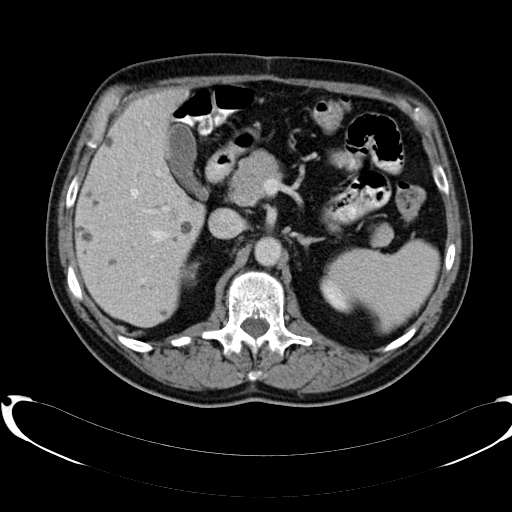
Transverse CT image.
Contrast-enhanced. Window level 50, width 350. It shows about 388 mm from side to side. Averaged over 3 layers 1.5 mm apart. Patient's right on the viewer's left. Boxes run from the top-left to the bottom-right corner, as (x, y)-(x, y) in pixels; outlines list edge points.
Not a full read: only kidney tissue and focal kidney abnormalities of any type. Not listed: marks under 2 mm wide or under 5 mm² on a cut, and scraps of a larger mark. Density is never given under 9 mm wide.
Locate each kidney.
Right kidney tissue: (184, 261)-(201, 283). Left kidney (319, 278)-(352, 313), at the level of its upper pole.
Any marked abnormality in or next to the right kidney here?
No. No lesion is recorded in the right kidney on this cut.
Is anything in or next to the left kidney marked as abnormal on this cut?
No. No focal abnormality is marked in the left kidney on this image.